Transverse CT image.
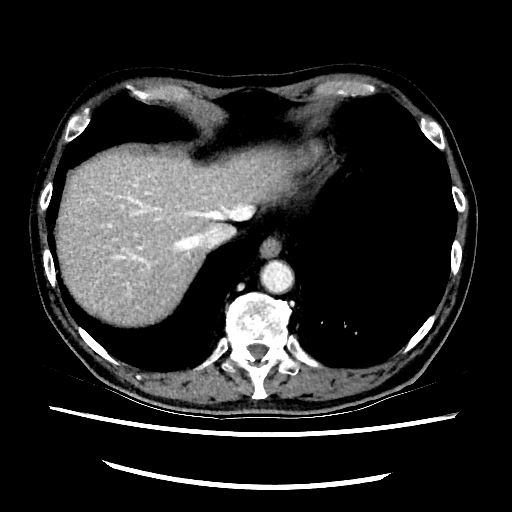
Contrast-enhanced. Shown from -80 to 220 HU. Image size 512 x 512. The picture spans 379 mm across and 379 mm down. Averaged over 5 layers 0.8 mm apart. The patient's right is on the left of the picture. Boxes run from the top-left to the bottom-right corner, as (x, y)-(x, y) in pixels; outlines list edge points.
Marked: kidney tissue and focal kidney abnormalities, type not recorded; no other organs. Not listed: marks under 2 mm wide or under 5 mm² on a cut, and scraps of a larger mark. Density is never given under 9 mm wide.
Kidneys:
No kidney is on this slice, which lies about 5 cm above the level of the kidneys.